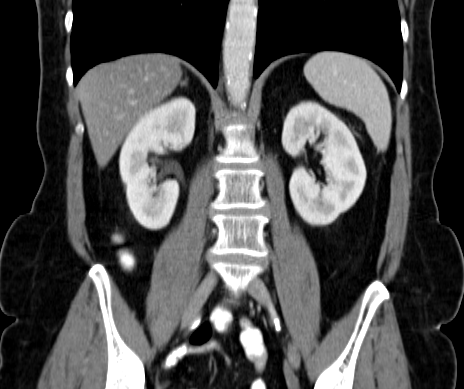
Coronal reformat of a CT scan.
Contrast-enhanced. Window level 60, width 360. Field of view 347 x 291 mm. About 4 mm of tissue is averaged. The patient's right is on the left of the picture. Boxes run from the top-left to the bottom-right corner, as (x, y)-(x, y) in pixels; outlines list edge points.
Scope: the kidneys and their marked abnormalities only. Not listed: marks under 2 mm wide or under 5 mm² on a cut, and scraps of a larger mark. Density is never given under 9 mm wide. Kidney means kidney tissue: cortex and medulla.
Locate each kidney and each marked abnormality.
Right kidney tissue: outline (178, 97) (189, 99) (195, 107) (196, 116) (194, 136) (189, 144) (183, 145) (179, 148) (169, 142) (162, 141) (159, 145) (148, 152) (147, 163) (150, 169) (149, 187) (153, 192) (158, 192) (164, 182) (169, 179) (177, 181) (179, 187) (179, 197) (170, 223) (160, 229) (151, 230) (142, 227) (131, 212) (126, 198) (126, 188) (120, 174) (119, 153) (122, 149) (128, 133) (142, 117) (153, 108). Left kidney tissue: outline (302, 102) (317, 102) (331, 112) (333, 112) (346, 124) (356, 139) (366, 166) (366, 182) (361, 195) (349, 209) (328, 226) (312, 226) (301, 219) (294, 207) (289, 191) (290, 180) (293, 171) (298, 166) (306, 167) (311, 177) (314, 179) (314, 183) (321, 189) (325, 187) (331, 182) (329, 180) (330, 172) (320, 162) (322, 153) (327, 148) (325, 146) (325, 138) (327, 136) (321, 131) (317, 129) (310, 132) (306, 140) (303, 153) (299, 157) (293, 157) (289, 155) (282, 144) (281, 138) (285, 118) (294, 106).
No focal abnormality is marked in either kidney on this image.